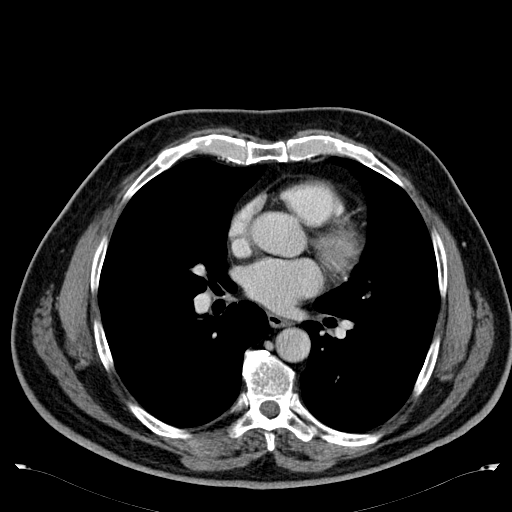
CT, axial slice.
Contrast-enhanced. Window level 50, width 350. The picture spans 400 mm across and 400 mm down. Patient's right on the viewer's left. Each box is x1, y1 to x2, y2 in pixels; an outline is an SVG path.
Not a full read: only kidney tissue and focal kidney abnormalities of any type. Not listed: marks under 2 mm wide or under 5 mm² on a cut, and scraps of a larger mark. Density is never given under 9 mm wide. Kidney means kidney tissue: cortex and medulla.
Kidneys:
This slice is about 12 cm above the level of the kidneys and shows no kidney.